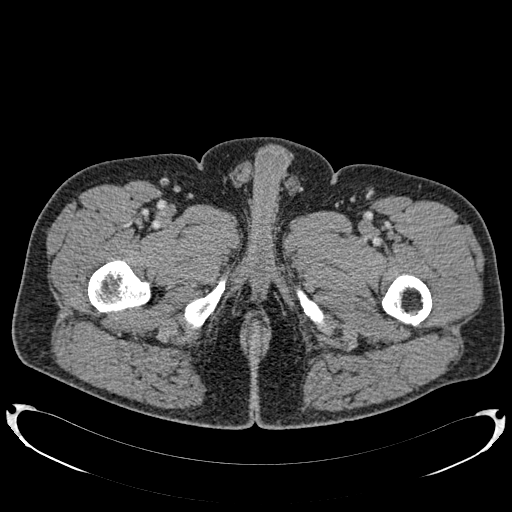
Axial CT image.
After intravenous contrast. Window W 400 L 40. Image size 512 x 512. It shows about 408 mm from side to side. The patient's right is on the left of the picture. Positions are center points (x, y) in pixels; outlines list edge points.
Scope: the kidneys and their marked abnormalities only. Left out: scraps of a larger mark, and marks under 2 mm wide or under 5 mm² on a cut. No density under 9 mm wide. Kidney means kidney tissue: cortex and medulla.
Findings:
No kidney is on this slice, which lies about 21 cm below the level of the kidneys.